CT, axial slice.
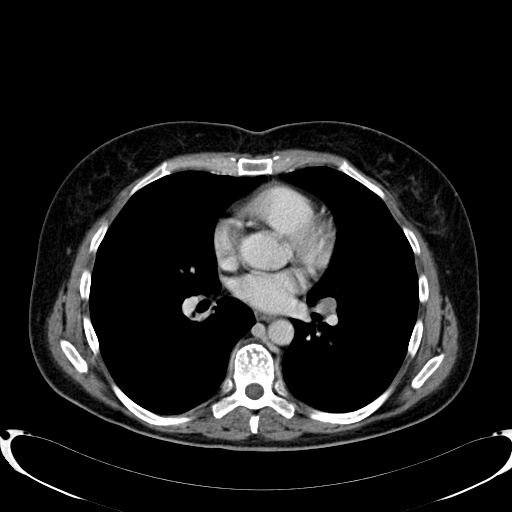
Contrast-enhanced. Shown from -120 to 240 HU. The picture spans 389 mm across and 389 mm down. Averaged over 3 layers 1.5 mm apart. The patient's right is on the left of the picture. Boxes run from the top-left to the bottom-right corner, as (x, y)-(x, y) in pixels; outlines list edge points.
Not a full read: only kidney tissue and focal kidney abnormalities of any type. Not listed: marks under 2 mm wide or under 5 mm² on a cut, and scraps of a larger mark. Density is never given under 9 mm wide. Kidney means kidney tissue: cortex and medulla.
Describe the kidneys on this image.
This slice is about 11 cm above the level of the kidneys and shows no kidney.